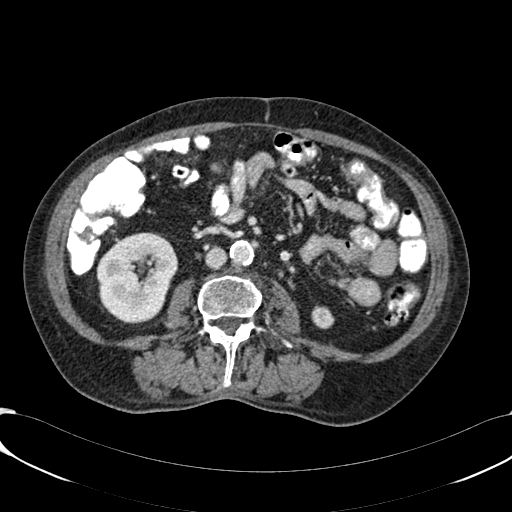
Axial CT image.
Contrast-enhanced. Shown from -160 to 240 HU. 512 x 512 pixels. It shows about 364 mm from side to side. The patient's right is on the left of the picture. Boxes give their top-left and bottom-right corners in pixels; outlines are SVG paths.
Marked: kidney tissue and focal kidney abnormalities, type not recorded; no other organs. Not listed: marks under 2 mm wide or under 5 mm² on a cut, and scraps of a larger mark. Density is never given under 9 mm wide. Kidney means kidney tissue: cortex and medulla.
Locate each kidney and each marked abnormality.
Right kidney tissue: x1=95 y1=231 x2=179 y2=324. Left kidney tissue: x1=311 y1=307 x2=335 y2=330, cut through its lower third.
No focal abnormality is marked in either kidney on this image.